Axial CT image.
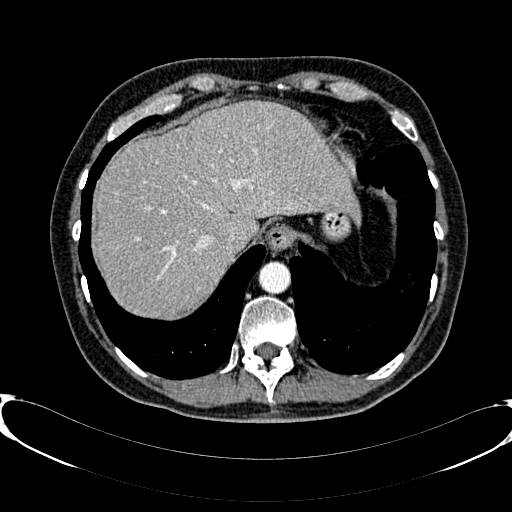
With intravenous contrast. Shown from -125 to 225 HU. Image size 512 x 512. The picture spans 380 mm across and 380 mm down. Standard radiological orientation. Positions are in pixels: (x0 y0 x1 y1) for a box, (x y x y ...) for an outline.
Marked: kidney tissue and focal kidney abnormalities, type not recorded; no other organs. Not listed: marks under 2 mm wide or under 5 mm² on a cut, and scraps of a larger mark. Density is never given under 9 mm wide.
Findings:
The slice lies above the level of the kidneys, by roughly 6 cm; no kidney tissue is cut.